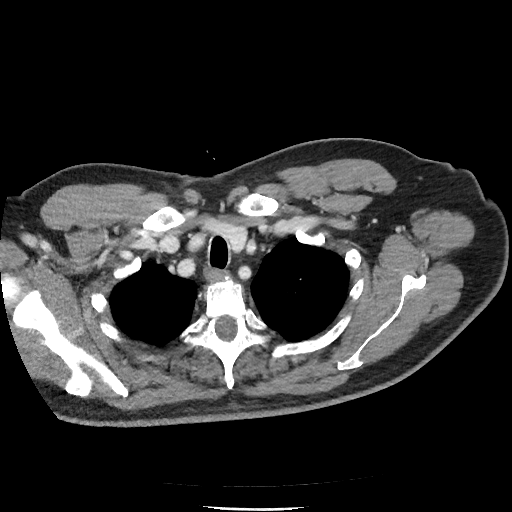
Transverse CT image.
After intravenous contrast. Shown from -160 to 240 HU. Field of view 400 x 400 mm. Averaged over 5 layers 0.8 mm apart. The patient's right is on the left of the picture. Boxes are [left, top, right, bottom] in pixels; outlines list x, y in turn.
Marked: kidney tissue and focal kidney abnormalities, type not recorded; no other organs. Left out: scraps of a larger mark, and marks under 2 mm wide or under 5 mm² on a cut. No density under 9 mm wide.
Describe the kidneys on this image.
The slice lies above the level of the kidney, by roughly 21 cm; no kidney tissue is cut.